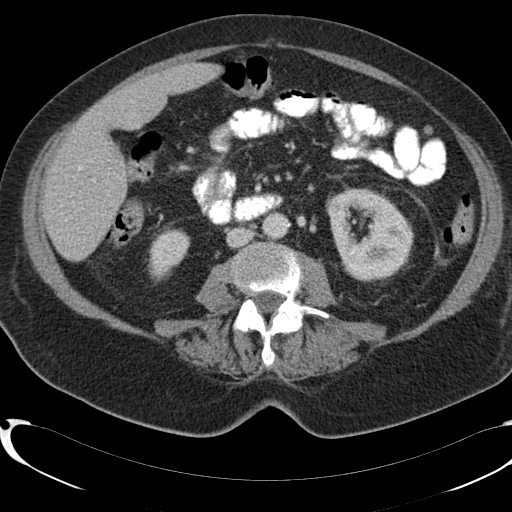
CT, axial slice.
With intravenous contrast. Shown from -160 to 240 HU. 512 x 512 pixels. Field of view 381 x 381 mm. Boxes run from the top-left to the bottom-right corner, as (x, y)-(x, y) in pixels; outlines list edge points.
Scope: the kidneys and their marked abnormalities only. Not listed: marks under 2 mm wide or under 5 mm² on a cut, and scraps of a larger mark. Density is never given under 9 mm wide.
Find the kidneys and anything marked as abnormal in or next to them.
Right kidney (147, 228)-(191, 279); the slice crosses its lower pole. Left kidney tissue: (326, 187)-(416, 283).
| Finding and side | Description | Size on this cut | Attenuation | Position |
|---|---|---|---|---|
| focal abnormality, left kidney | seen only at its margin on this cut | - | - | (334, 203)-(340, 210) |
The right kidney shows no marked focal abnormality here.